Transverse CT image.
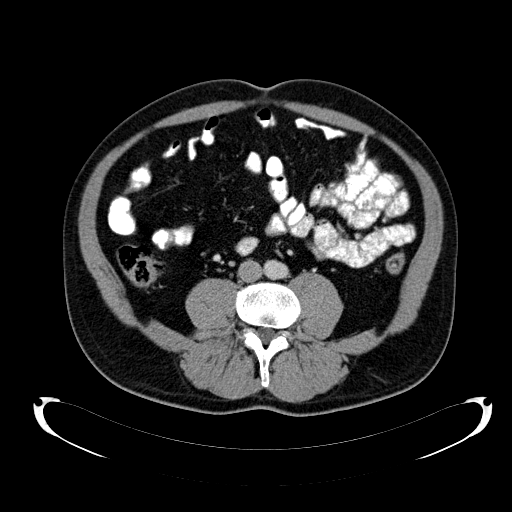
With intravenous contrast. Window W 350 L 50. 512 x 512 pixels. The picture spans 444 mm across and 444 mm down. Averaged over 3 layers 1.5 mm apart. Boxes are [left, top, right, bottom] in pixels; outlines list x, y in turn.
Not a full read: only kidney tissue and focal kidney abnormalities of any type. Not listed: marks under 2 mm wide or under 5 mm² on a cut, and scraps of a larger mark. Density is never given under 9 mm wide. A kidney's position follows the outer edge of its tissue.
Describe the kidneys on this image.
No kidney is on this slice, which lies less than 3 cm below the level of the kidneys.